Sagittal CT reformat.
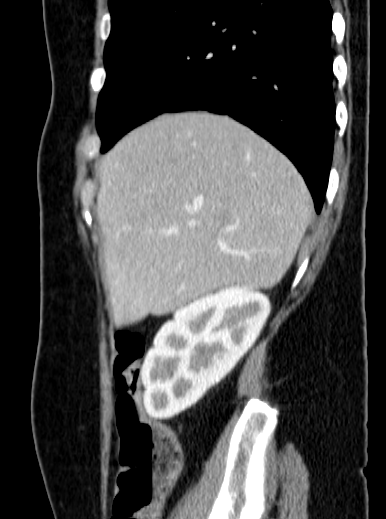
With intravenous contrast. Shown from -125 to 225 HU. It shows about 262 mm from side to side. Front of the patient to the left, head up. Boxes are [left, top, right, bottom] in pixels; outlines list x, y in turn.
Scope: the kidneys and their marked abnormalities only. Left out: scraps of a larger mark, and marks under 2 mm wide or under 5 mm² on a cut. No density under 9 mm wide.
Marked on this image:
The right renal parenchyma is at [140, 283, 272, 421].
No abnormality is recorded in the right kidney on this cut.